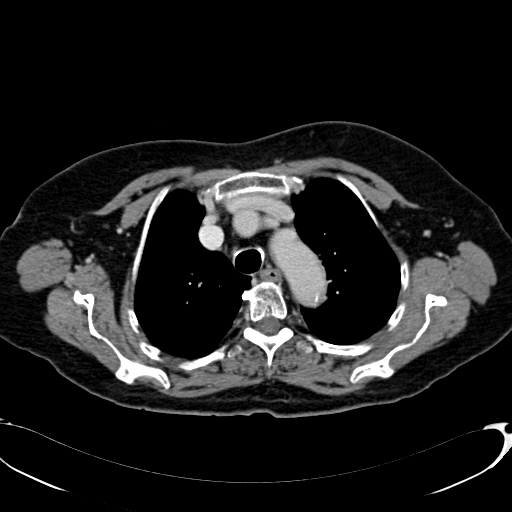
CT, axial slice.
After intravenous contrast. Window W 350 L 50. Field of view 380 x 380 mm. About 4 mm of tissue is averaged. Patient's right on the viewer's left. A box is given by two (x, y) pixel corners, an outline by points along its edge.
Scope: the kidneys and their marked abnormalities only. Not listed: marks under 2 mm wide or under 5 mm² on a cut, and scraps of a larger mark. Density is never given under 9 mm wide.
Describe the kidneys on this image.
The slice lies above the level of the kidneys, by roughly 21 cm; no kidney tissue is cut.